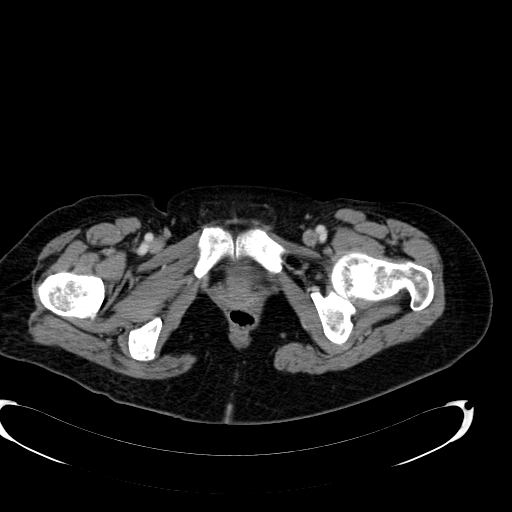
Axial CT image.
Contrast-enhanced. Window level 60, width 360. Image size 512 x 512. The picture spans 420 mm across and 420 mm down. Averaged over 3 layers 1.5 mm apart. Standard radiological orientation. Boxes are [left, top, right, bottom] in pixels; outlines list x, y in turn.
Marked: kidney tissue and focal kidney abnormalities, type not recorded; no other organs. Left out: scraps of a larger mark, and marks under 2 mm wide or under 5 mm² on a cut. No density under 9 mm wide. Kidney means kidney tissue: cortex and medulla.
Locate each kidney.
The slice lies below the level of the kidneys, by about 21 cm; no kidney tissue is cut.
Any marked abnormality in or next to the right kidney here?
No.
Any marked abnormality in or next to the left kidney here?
No.